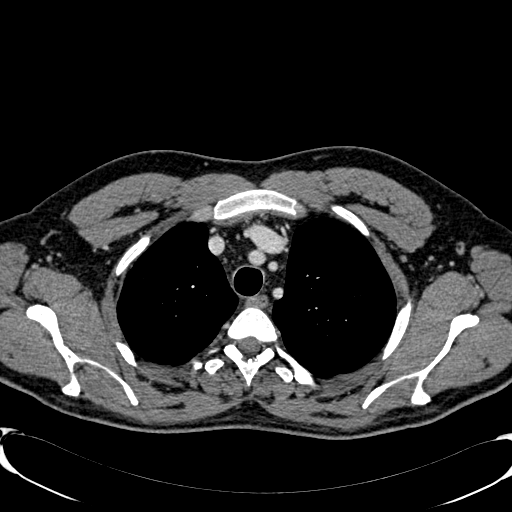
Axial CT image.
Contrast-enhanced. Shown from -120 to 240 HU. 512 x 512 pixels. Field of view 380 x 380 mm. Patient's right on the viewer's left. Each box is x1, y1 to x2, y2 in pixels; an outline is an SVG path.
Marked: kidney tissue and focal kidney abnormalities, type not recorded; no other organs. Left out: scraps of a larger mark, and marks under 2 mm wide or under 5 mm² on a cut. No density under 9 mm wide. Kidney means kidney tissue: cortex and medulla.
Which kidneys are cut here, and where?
This slice is roughly 21 cm above the level of the kidneys and shows no kidney.
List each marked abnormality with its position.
None.